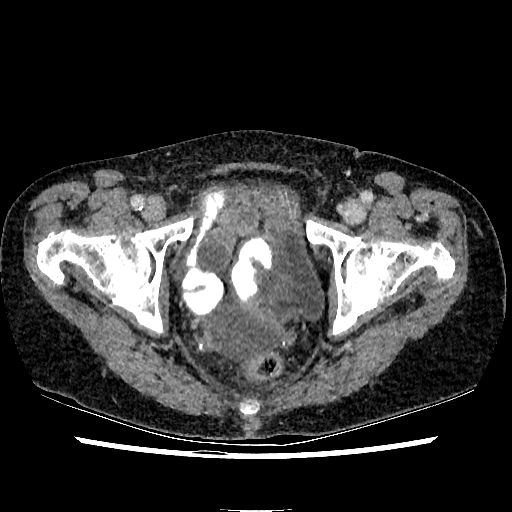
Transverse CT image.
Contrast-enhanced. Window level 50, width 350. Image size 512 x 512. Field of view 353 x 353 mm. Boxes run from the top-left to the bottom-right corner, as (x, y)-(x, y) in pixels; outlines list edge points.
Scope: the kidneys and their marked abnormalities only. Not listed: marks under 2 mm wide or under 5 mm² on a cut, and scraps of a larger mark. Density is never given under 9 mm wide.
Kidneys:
This slice is about 16 cm below the level of the kidneys and shows no kidney.